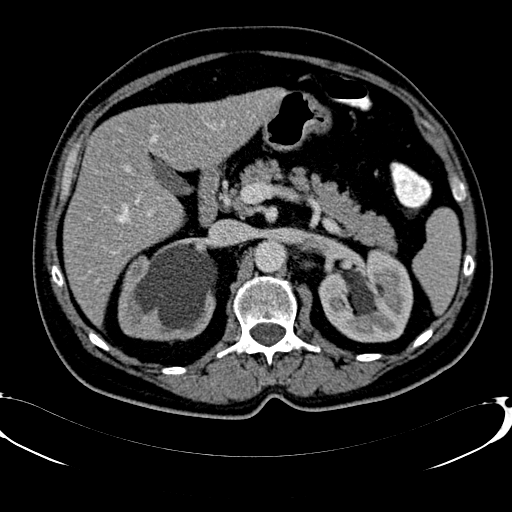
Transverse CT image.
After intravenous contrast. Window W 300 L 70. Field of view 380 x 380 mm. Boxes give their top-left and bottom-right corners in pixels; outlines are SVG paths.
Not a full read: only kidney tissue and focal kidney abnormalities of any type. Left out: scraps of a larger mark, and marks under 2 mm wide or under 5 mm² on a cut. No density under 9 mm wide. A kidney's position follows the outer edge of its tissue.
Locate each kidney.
Right kidney tissue: x1=115 y1=254 x2=216 y2=343. The left renal parenchyma is at x1=317 y1=249 x2=416 y2=344.
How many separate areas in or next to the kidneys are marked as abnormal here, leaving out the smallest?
None.
No focal abnormality is marked in either kidney on this image.